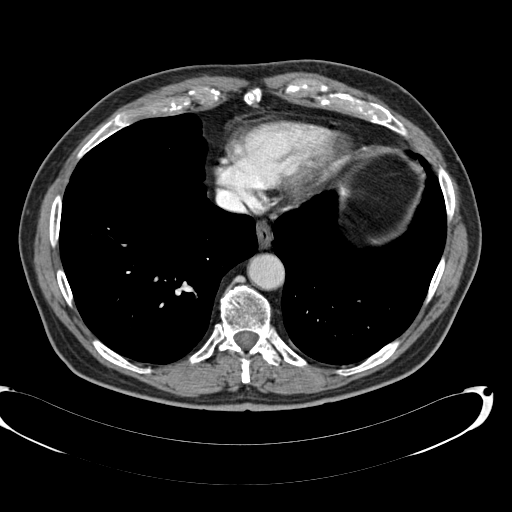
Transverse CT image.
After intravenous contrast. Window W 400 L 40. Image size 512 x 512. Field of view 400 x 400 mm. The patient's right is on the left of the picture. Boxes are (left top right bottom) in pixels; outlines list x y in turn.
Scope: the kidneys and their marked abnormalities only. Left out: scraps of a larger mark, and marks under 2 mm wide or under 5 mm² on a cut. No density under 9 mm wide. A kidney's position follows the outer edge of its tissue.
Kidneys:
No kidney is on this slice, which lies about 8 cm above the level of the kidney.